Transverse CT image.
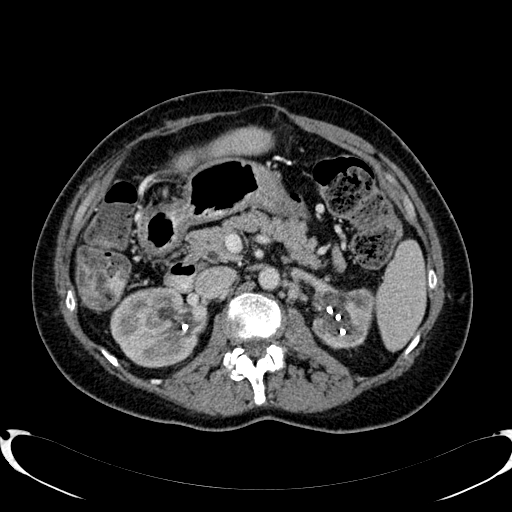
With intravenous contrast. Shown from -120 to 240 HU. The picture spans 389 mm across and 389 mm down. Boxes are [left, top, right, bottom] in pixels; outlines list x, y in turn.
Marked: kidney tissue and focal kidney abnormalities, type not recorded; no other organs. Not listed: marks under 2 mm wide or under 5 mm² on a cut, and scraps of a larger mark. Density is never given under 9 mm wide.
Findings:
Right kidney tissue: outline [154, 288, 172, 289, 175, 292, 177, 292, 181, 296, 180, 305, 182, 307, 168, 307, 163, 309, 158, 315, 158, 319, 166, 320, 168, 323, 165, 323, 169, 324, 169, 327, 172, 330, 169, 330, 178, 331, 179, 336, 180, 332, 187, 334, 196, 332, 198, 335, 198, 341, 190, 355, 177, 364, 166, 366, 164, 368, 159, 369, 148, 369, 130, 359, 117, 343, 114, 337, 113, 339, 111, 332, 111, 320, 116, 309, 130, 295, 135, 294, 135, 292, 137, 291, 149, 290], cut through its mid portion. Left kidney tissue: outline [355, 289, 364, 289, 371, 294, 371, 324, 363, 341, 359, 345, 353, 348, 334, 348, 326, 343, 314, 330, 312, 330, 312, 324, 314, 320, 318, 317, 324, 317, 325, 325, 331, 333, 337, 336, 344, 336, 348, 334, 352, 330, 352, 325, 346, 314, 345, 306, 350, 293].
No lesion is recorded in either kidney on this cut.